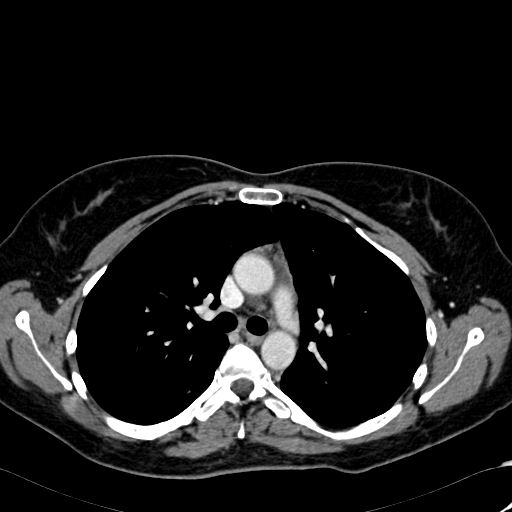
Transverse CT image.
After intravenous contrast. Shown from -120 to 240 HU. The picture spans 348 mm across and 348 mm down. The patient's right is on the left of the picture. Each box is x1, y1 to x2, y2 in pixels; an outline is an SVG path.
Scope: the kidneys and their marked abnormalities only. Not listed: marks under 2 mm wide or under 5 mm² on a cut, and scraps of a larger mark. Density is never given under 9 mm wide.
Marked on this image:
No kidney is on this slice, which lies about 16 cm above the level of the kidneys.